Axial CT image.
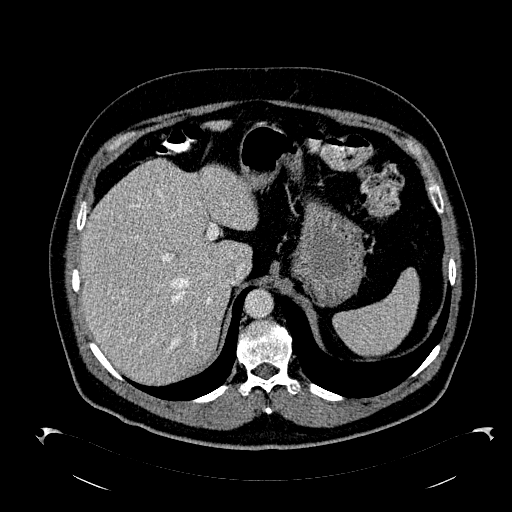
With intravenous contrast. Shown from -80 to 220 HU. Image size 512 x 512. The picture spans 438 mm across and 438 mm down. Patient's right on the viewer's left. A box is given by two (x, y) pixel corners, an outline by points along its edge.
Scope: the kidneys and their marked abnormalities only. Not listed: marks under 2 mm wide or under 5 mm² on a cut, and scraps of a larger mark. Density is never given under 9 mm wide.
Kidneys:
No kidney is on this slice, which lies roughly 3 cm above the level of the kidneys.